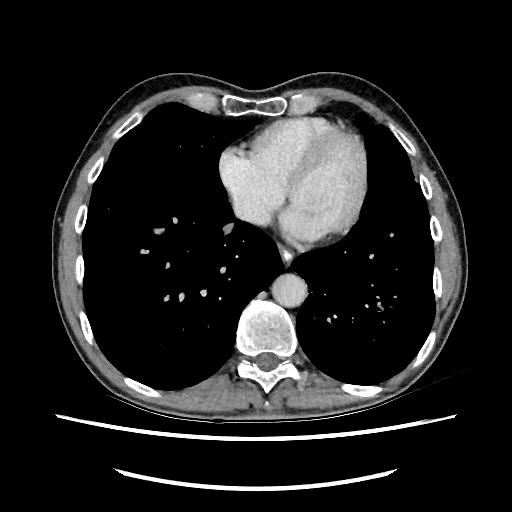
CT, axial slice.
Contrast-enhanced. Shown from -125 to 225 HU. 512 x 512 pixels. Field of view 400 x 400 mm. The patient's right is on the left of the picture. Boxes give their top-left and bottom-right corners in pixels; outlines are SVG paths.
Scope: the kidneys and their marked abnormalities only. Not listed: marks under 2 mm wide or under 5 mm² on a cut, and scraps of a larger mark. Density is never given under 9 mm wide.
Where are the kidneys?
No kidney is on this slice, which lies about 6 cm above the level of the kidneys.
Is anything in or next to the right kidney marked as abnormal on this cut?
No.
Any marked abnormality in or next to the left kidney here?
No.